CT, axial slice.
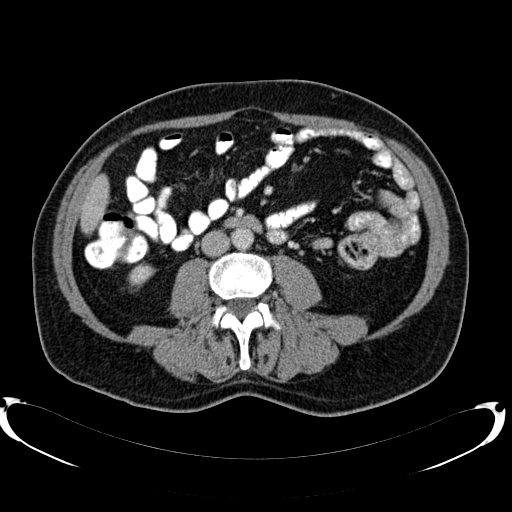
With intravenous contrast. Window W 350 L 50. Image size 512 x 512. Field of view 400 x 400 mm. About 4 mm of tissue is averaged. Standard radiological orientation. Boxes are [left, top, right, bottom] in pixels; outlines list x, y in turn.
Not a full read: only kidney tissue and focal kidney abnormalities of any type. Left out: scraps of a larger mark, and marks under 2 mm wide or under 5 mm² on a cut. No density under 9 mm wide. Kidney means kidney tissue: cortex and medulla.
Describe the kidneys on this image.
Right kidney [129, 263, 156, 287], at the level of its lower pole. The left kidney ends at about this level.
The right kidney shows no marked abnormality here.